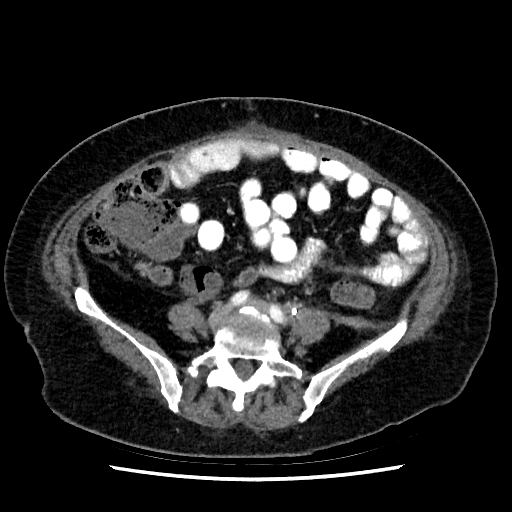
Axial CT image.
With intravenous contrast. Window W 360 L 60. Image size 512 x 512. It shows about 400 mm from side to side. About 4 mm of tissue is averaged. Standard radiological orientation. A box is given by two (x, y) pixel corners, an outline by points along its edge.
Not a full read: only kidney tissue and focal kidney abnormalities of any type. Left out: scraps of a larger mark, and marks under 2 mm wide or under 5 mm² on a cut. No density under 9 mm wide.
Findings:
No kidney is on this slice, which lies roughly 3 cm below the level of the kidneys.